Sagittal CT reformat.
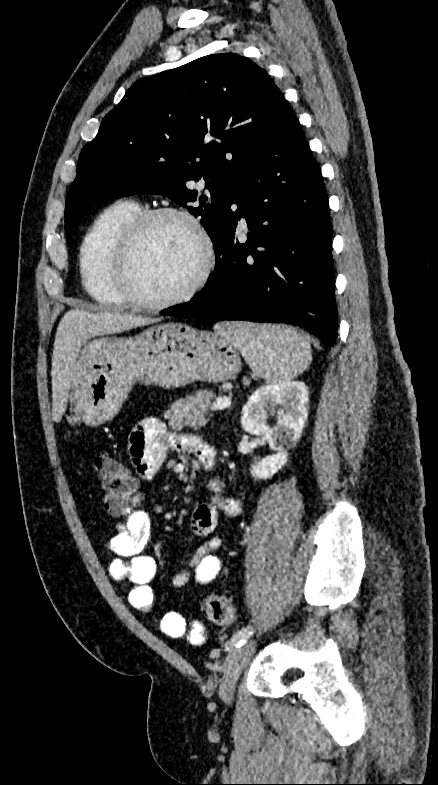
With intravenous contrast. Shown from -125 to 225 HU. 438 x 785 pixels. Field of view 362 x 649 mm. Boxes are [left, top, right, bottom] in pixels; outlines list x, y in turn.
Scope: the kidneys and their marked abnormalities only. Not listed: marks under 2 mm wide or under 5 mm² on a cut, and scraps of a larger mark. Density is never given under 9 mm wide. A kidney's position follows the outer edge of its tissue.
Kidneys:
Left kidney tissue: outline [289, 381, 301, 381, 306, 385, 309, 390, 309, 404, 307, 407, 306, 425, 297, 442, 291, 441, 291, 437, 293, 435, 291, 433, 287, 435, 281, 429, 278, 430, 277, 431, 279, 435, 276, 439, 276, 444, 278, 446, 281, 445, 287, 452, 286, 464, 281, 469, 279, 469, 275, 474, 268, 478, 257, 478, 252, 471, 253, 466, 265, 457, 273, 455, 276, 452, 271, 449, 270, 445, 263, 437, 248, 433, 243, 428, 241, 422, 243, 408, 254, 392, 261, 386, 280, 384].
Lesion of the left kidney, mid portion, 20 mm, at [275, 427, 298, 452]; mean about 25 HU, darker than the nearby kidney tissue (about 120 HU).